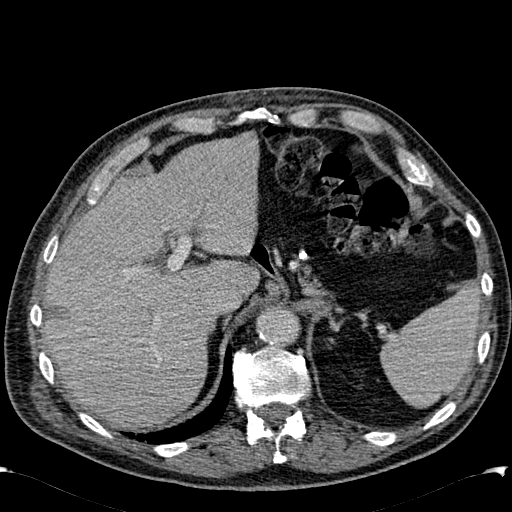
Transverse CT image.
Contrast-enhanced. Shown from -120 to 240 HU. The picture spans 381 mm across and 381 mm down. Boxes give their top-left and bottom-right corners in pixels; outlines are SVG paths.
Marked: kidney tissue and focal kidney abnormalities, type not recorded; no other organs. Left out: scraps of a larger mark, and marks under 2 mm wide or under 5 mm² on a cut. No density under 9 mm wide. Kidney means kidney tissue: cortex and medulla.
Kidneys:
No kidney is on this slice, which lies less than 3 cm above the level of the kidneys.